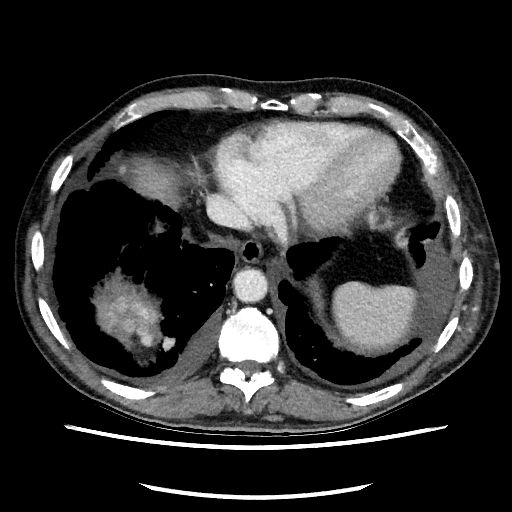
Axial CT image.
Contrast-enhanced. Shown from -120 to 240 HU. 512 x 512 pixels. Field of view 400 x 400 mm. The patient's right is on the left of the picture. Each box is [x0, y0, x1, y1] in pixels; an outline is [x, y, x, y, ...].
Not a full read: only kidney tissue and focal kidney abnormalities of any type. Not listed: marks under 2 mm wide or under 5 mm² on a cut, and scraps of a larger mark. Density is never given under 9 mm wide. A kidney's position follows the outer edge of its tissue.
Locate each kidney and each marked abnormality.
The slice lies above the level of the kidneys, by about 4 cm; no kidney tissue is cut.